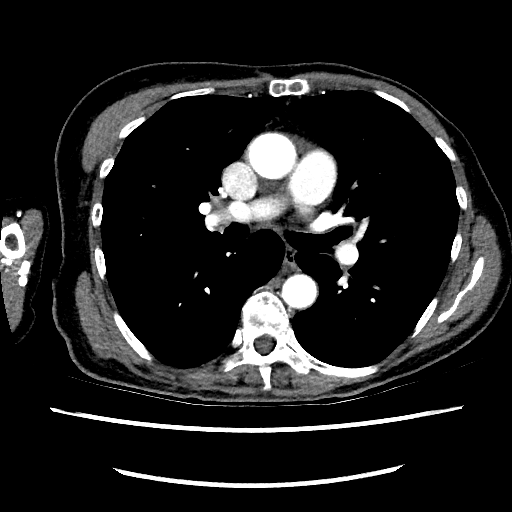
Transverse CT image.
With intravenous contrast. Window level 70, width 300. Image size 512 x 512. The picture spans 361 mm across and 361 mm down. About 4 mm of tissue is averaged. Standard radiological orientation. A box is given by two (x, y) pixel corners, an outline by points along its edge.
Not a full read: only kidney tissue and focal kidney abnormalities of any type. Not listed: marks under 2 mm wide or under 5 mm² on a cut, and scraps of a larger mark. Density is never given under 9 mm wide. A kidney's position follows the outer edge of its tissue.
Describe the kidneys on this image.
No kidney is on this slice, which lies about 11 cm above the level of the kidneys.